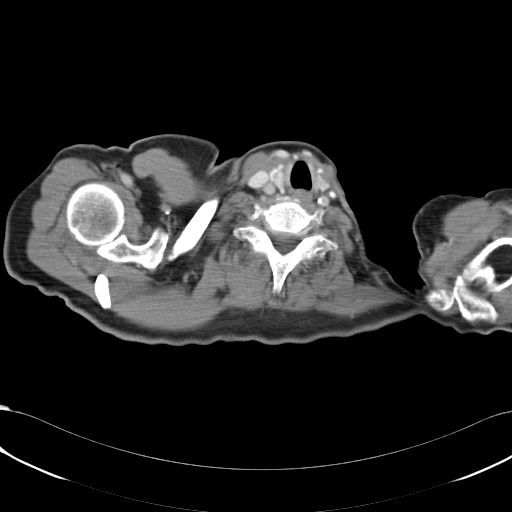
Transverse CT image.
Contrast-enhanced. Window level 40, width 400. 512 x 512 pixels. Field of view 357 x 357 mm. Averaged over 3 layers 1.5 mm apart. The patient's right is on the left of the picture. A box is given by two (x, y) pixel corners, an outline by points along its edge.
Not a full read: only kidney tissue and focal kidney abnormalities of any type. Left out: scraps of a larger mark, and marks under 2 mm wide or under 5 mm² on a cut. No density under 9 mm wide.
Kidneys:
No kidney is on this slice, which lies about 29 cm above the level of the kidneys.